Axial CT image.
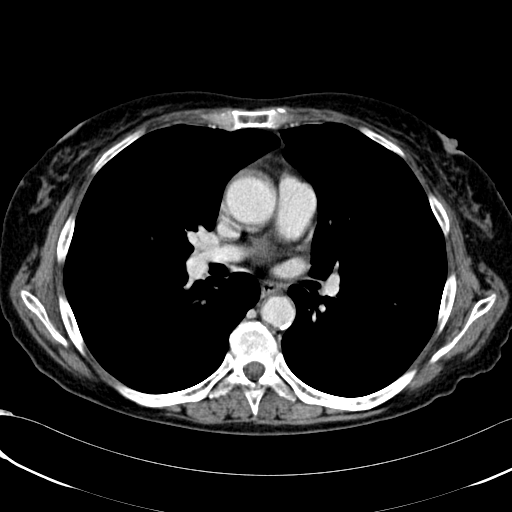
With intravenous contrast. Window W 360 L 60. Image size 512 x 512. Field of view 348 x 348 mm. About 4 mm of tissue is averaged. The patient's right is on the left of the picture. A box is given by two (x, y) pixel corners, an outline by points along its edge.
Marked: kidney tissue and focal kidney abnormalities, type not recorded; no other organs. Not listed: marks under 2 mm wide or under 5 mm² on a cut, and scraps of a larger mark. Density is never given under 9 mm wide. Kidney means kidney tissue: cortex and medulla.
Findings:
No kidney is on this slice, which lies roughly 14 cm above the level of the kidneys.